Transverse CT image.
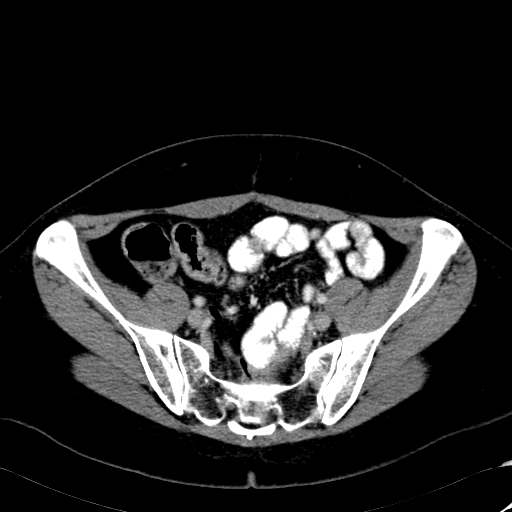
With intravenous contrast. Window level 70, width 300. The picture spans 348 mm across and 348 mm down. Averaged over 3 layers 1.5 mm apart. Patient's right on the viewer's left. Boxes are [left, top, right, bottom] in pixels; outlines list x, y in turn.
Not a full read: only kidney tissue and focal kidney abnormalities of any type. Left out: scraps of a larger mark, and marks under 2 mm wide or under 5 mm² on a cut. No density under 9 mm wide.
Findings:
This slice is roughly 5 cm below the level of the kidneys and shows no kidney.